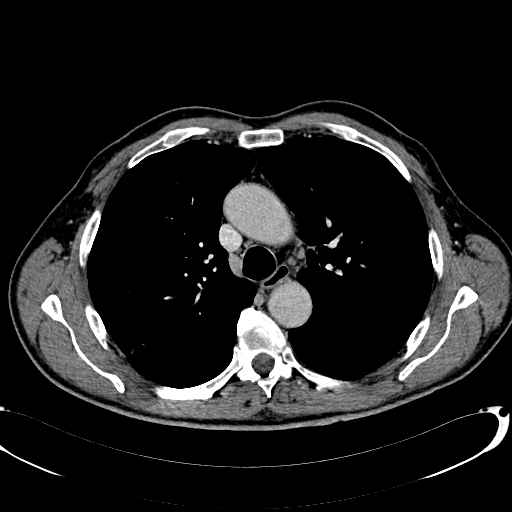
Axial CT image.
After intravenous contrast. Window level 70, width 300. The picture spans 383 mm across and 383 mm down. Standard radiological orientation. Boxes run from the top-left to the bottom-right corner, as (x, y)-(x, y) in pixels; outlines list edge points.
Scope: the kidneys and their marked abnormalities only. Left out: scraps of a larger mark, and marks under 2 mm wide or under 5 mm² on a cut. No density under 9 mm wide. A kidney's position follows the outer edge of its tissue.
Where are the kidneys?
The slice lies above the level of the kidneys, by roughly 21 cm; no kidney tissue is cut.
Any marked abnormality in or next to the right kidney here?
No.
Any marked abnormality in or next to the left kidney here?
No.